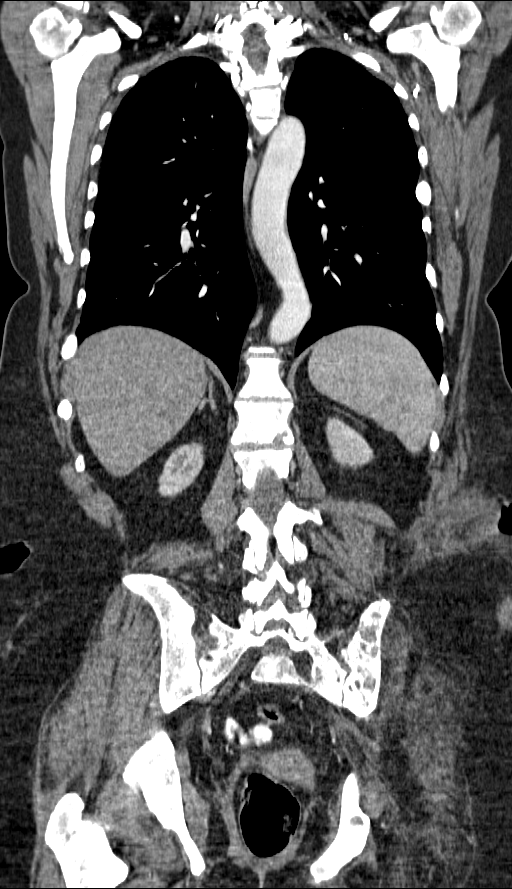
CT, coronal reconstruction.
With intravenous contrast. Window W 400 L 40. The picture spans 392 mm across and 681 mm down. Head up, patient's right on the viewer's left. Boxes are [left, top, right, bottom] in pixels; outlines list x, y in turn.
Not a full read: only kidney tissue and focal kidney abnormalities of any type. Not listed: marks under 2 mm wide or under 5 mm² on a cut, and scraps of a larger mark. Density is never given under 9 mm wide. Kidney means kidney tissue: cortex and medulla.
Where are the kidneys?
Right kidney [157, 441, 205, 500]. The left renal parenchyma is at [324, 417, 376, 468].
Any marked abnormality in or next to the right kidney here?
No. No focal abnormality is marked in the right kidney on this image.
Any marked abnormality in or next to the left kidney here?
No. No focal abnormality is marked in the left kidney on this image.